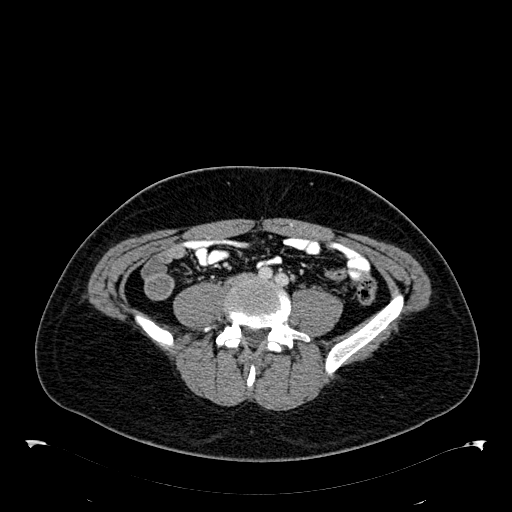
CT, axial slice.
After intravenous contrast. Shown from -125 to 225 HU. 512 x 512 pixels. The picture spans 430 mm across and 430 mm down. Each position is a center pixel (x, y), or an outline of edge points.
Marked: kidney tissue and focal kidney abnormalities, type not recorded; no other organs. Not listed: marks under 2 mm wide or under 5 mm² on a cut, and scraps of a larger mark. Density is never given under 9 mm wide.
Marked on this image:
No kidney is on this slice, which lies roughly 6 cm below the level of the kidneys.